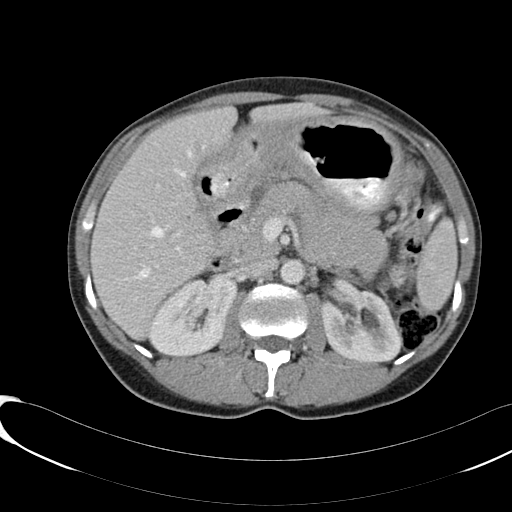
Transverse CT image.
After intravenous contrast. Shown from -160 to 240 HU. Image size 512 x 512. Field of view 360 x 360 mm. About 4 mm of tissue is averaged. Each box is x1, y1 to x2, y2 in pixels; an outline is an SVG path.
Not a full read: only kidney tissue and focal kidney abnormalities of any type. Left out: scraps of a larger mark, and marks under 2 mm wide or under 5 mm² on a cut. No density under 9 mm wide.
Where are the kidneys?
Right kidney x1=147 y1=276 x2=238 y2=358; the slice crosses its middle third. Left kidney x1=320 y1=290 x2=403 y2=365; the slice crosses its middle third.
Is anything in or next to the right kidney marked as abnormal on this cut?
No. The right kidney shows no marked focal lesion here.
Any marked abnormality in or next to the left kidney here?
No. No focal abnormality is marked in the left kidney on this image.